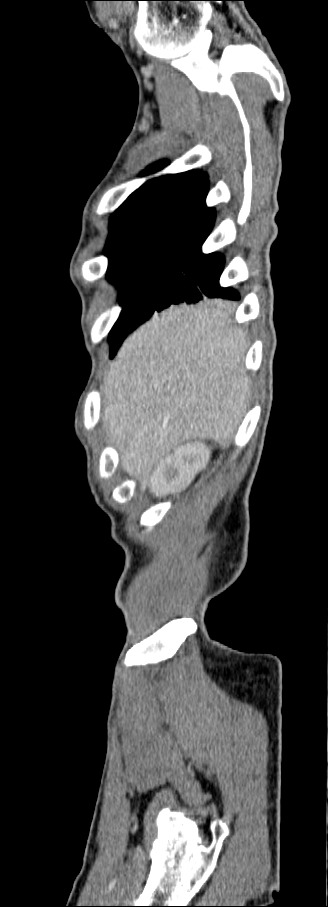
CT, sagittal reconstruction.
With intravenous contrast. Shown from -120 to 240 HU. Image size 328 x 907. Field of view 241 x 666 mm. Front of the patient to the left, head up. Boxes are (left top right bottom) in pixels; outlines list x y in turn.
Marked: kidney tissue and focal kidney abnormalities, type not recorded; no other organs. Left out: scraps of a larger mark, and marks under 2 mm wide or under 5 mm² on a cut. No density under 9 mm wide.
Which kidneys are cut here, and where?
Right kidney tissue: outline (201 441 210 447 210 453 208 455 206 463 187 482 188 485 177 492 169 492 165 496 152 496 152 493 148 488 146 480 159 462 166 456 171 455 180 447 184 447 188 443 199 443).
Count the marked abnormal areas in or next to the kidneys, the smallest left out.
None.
The right kidney shows no marked focal abnormality here.